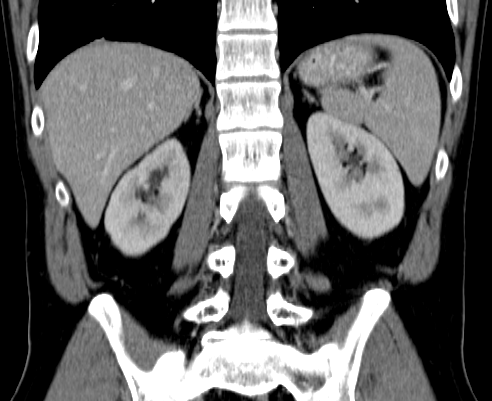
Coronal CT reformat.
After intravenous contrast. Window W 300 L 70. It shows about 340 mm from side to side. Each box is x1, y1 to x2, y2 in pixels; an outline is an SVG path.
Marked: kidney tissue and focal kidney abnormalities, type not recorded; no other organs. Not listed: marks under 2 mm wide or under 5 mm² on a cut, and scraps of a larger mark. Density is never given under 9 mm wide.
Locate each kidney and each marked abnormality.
Right kidney x1=102 y1=137 x2=192 y2=258. Left kidney x1=305 y1=110 x2=405 y2=239.
No focal abnormality is marked in either kidney on this image.